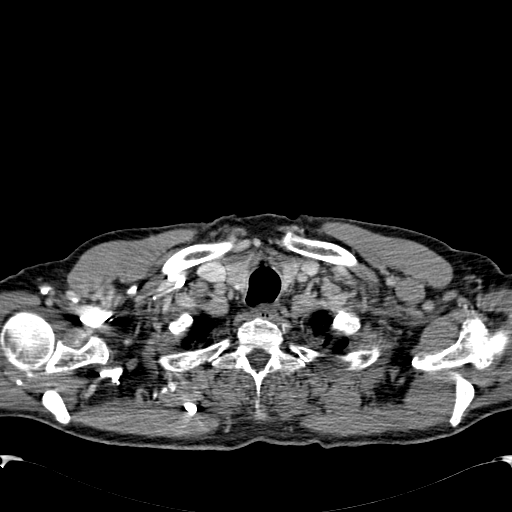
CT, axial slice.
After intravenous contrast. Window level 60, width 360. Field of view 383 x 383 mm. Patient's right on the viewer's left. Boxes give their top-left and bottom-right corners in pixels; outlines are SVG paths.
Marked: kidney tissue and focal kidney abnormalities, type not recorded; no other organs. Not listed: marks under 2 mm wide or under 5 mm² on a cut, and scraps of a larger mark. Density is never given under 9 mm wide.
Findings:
This slice is roughly 25 cm above the level of the kidneys and shows no kidney.